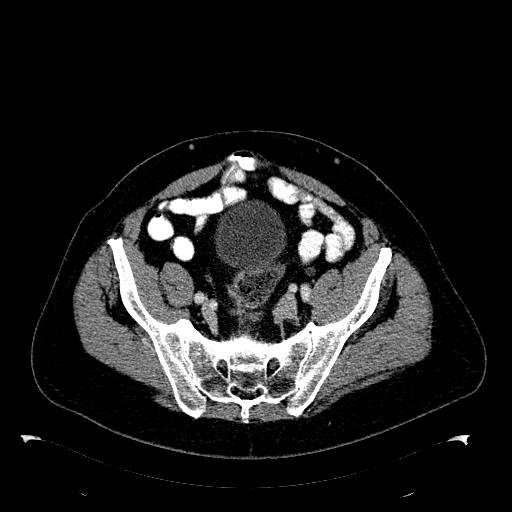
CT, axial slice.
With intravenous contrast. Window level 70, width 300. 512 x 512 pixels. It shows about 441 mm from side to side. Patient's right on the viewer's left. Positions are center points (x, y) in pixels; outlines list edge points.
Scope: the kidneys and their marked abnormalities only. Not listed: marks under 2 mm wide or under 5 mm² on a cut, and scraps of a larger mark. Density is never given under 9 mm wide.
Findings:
This slice is roughly 11 cm below the level of the kidneys and shows no kidney.